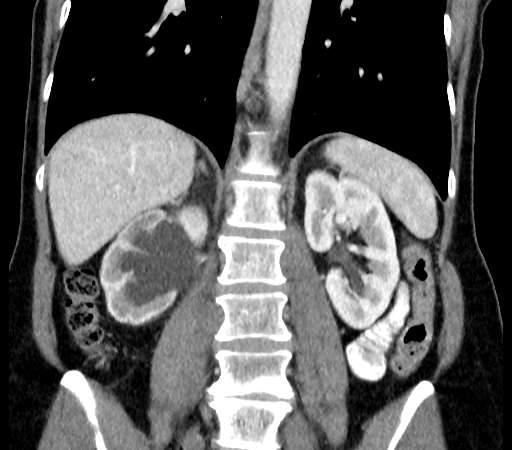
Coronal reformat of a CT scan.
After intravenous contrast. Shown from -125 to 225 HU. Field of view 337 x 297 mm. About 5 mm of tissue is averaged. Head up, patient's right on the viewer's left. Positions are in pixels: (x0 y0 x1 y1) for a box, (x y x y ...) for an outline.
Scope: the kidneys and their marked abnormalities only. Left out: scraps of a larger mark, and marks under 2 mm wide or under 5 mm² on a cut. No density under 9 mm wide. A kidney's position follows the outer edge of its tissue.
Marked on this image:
Right kidney tissue: in two parts, outline (152 210 164 211 166 213 166 218 150 235 141 236 135 244 135 250 128 255 124 267 128 272 132 272 132 277 127 285 127 288 131 295 138 300 151 298 158 293 162 293 169 290 175 290 176 297 170 308 163 314 146 324 141 326 132 326 116 320 109 312 105 292 103 290 100 280 100 272 105 253 119 234 139 216) and outline (186 211 201 212 204 215 207 224 205 235 201 241 197 241 194 239 184 229 184 225 180 218 180 215). Left kidney (303 169 402 331).
No focal abnormality is marked in either kidney on this image.